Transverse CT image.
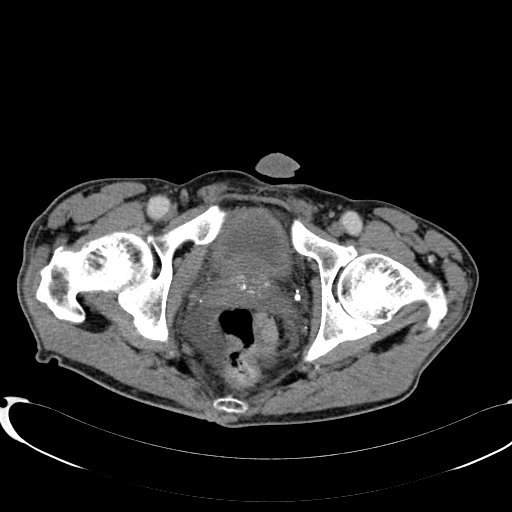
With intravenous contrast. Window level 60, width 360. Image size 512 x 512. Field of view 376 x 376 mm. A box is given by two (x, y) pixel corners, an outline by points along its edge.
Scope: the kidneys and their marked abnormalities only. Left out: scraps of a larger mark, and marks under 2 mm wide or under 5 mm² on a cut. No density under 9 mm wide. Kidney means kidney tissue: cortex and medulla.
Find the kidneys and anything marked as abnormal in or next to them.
This slice is roughly 20 cm below the level of the kidneys and shows no kidney.